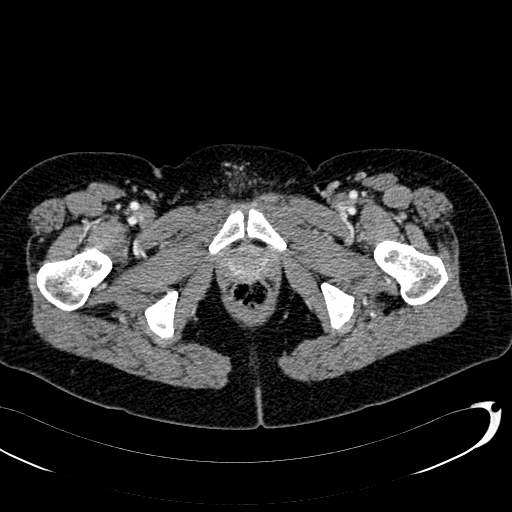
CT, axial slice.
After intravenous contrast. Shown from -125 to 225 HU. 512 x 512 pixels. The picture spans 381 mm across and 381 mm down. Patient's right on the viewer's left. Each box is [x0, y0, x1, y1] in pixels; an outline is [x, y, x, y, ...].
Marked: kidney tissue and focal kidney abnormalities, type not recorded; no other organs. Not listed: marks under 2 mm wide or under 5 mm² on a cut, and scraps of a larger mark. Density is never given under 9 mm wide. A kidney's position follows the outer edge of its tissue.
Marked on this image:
This slice is about 18 cm below the level of the kidneys and shows no kidney.